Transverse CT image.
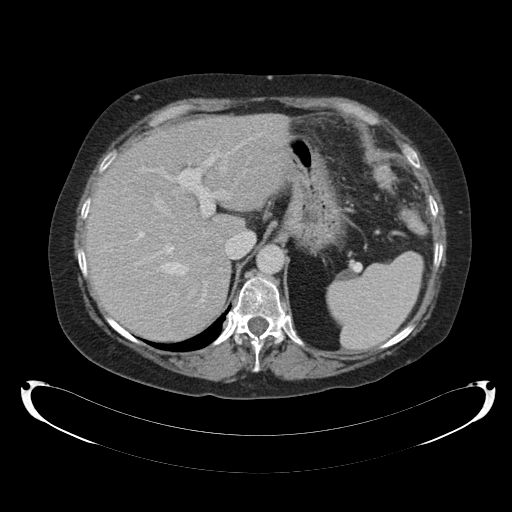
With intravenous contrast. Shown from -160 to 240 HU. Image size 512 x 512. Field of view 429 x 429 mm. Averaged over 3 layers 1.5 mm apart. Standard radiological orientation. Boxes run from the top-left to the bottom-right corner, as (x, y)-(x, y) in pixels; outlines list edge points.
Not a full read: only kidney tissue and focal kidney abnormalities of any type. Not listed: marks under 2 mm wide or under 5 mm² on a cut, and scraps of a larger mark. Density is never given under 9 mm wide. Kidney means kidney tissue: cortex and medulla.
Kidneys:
The slice lies above the level of the kidney, by less than 3 cm; no kidney tissue is cut.